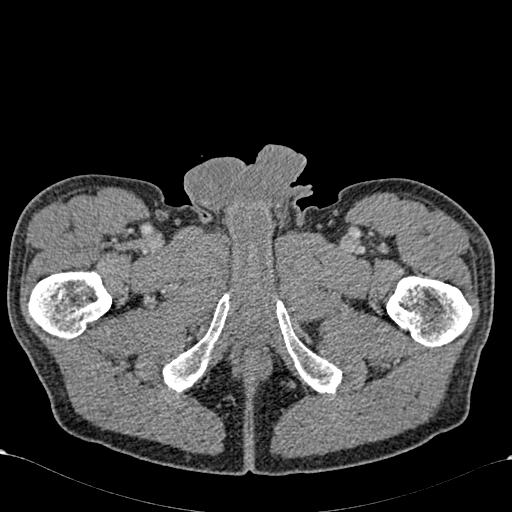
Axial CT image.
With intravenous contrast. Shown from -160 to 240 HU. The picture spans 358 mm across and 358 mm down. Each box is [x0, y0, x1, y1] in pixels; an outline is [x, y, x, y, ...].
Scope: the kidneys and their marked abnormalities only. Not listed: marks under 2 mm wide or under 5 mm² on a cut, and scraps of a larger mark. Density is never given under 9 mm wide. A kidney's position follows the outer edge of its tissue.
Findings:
No kidney is on this slice, which lies roughly 23 cm below the level of the kidney.